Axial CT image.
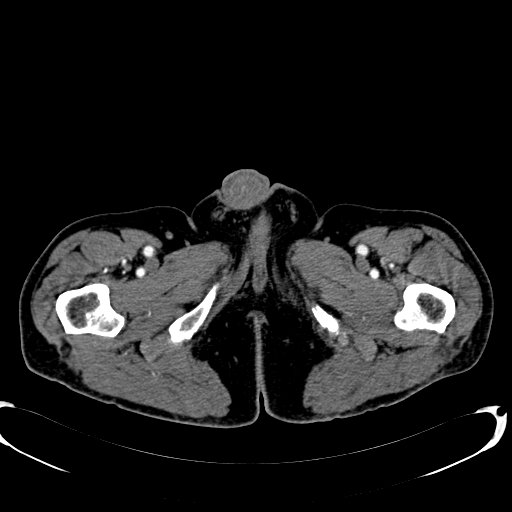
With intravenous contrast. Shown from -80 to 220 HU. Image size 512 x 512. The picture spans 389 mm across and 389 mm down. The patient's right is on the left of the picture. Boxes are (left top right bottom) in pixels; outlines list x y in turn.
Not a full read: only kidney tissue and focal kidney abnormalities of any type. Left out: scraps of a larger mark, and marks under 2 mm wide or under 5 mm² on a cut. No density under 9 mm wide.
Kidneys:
No kidney is on this slice, which lies about 24 cm below the level of the kidney.